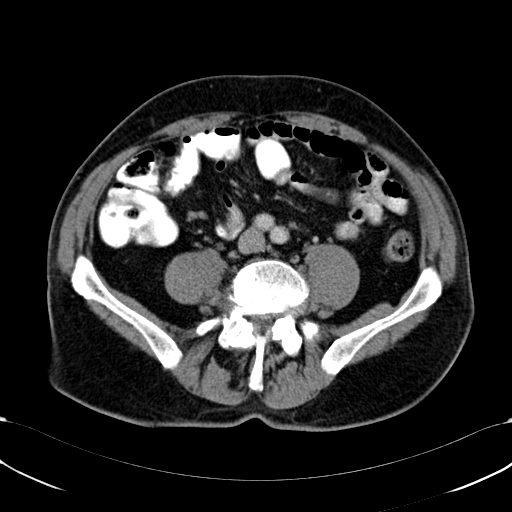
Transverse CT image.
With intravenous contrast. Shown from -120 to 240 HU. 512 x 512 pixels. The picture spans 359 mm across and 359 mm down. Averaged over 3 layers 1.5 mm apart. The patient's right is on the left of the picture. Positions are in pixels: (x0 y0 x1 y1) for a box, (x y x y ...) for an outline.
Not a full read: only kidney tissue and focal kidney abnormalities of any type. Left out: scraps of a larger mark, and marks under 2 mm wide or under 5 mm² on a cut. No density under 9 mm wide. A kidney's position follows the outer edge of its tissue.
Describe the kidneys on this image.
No kidney is on this slice, which lies about 3 cm below the level of the kidneys.